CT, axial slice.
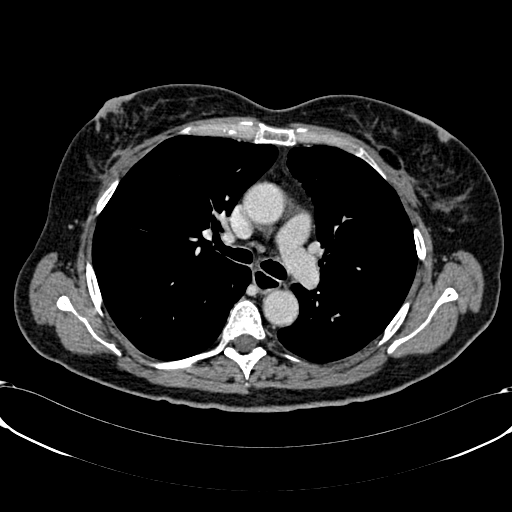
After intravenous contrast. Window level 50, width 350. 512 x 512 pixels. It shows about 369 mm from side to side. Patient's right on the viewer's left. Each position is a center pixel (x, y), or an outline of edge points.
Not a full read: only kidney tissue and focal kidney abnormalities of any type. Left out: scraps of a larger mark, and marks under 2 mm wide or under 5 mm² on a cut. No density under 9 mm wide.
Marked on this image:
No kidney is on this slice, which lies about 15 cm above the level of the kidneys.